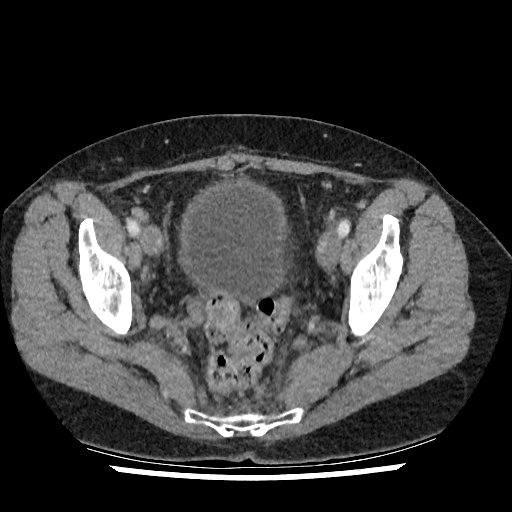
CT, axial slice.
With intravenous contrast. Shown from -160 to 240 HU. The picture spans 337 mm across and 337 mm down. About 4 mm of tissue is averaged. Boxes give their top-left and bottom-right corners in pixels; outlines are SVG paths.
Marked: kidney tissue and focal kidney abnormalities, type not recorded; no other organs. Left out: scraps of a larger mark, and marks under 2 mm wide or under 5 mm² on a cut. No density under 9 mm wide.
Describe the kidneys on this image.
No kidney is on this slice, which lies roughly 13 cm below the level of the kidneys.